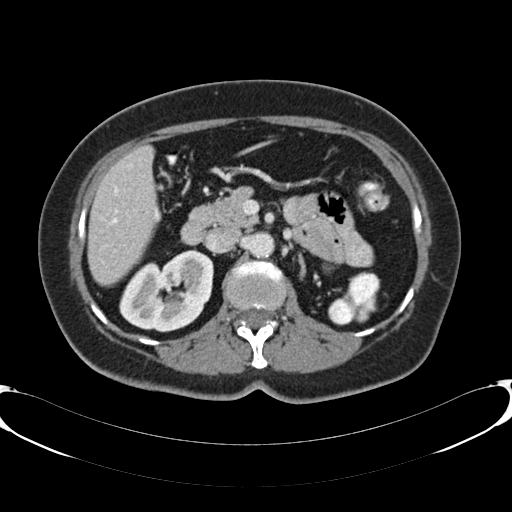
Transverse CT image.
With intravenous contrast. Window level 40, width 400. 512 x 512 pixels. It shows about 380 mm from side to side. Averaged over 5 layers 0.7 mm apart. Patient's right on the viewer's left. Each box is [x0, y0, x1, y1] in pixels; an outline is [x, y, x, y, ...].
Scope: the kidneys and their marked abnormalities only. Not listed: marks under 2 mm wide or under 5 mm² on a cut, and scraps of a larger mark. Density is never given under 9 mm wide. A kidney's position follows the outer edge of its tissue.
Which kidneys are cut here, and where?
Right kidney [117, 249, 216, 334]. The left kidney is absent.
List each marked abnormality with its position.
The right kidney shows no marked focal abnormality here.